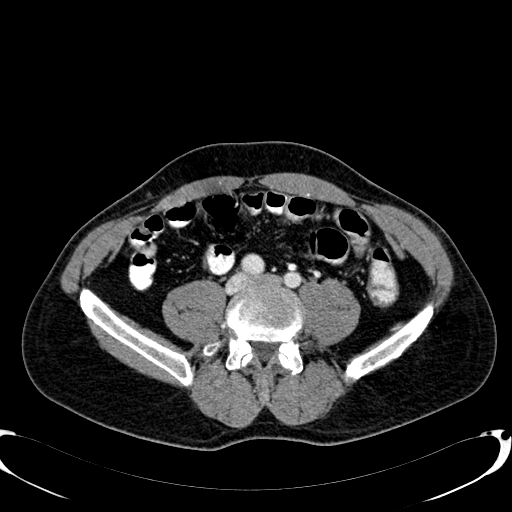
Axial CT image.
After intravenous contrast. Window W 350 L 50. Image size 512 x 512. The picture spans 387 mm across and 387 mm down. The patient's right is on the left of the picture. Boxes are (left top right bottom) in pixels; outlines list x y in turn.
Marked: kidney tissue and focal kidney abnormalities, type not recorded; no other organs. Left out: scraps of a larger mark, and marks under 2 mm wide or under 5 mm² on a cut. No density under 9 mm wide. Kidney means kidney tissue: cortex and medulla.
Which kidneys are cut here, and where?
No kidney is on this slice, which lies roughly 8 cm below the level of the kidney.
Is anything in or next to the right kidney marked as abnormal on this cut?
No.
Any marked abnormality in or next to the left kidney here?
No.